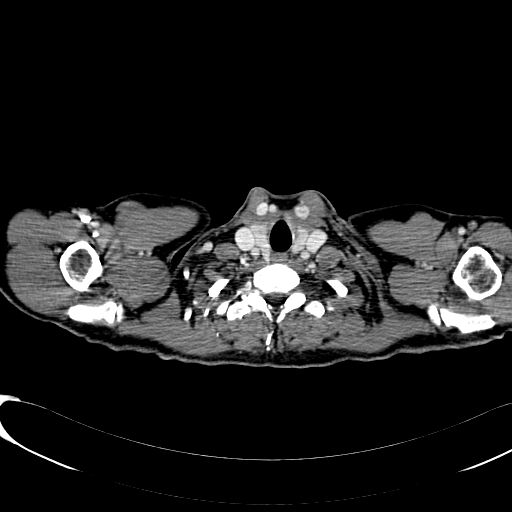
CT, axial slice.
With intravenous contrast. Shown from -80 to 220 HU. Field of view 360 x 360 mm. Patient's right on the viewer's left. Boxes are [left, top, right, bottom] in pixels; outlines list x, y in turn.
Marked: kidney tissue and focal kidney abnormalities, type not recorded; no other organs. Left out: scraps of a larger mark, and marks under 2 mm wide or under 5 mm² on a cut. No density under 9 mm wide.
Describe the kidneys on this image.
No kidney is on this slice, which lies about 26 cm above the level of the kidneys.